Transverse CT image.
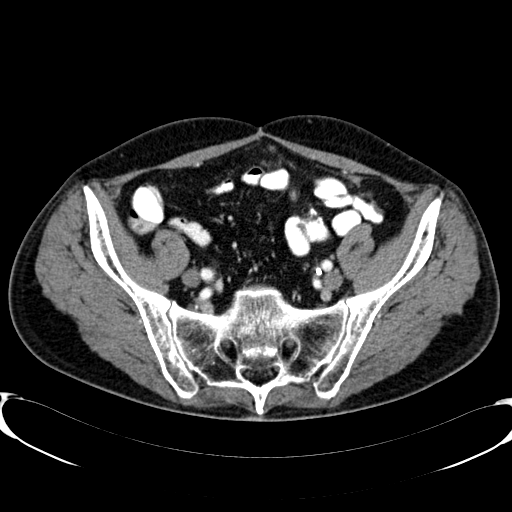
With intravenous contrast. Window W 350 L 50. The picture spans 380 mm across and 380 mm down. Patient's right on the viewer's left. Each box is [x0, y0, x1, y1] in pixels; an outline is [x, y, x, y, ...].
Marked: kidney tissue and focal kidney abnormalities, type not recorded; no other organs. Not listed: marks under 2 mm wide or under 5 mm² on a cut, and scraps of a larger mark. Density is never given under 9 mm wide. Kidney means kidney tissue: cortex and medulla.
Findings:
No kidney is on this slice, which lies roughly 11 cm below the level of the kidneys.